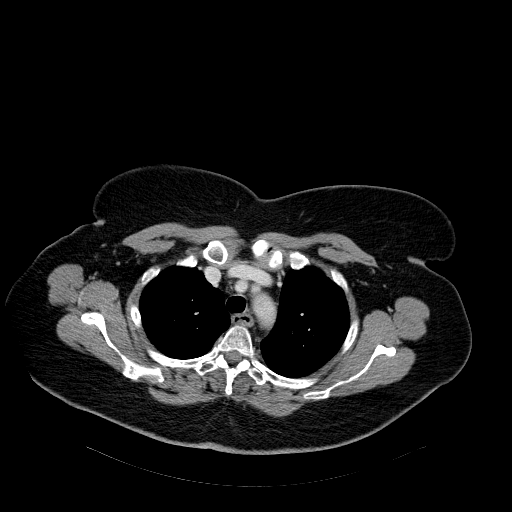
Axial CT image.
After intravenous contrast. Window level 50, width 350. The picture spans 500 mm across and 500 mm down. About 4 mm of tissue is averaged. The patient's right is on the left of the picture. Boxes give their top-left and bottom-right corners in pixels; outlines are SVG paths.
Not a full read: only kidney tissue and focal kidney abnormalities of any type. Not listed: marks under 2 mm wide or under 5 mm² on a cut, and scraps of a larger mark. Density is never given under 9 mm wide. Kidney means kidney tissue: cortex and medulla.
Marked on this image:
The slice lies above the level of the kidneys, by about 21 cm; no kidney tissue is cut.